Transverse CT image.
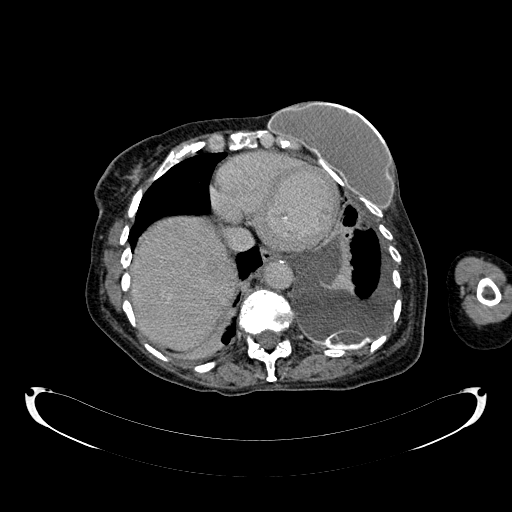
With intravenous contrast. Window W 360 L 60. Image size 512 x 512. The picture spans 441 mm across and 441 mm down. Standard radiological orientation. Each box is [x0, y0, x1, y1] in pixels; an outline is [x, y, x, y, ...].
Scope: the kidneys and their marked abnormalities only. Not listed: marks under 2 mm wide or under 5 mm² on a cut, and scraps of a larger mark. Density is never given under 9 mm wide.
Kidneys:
This slice is about 3 cm above the level of the kidneys and shows no kidney.